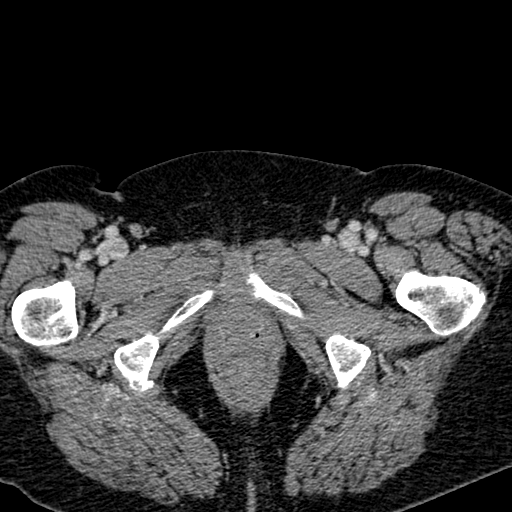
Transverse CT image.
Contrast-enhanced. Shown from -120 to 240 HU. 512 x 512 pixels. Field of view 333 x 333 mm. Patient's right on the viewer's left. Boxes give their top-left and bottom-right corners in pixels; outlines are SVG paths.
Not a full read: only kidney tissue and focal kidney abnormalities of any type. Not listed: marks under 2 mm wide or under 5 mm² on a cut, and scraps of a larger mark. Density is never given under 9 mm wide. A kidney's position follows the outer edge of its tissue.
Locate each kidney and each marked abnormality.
This slice is roughly 20 cm below the level of the kidneys and shows no kidney.